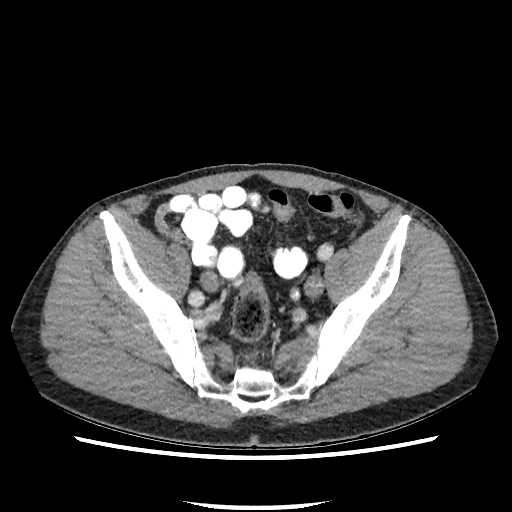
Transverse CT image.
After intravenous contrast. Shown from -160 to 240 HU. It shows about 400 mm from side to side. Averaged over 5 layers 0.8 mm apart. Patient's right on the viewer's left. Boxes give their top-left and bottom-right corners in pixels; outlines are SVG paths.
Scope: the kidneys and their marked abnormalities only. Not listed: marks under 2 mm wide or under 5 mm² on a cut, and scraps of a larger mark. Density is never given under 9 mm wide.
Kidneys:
No kidney is on this slice, which lies about 13 cm below the level of the kidneys.